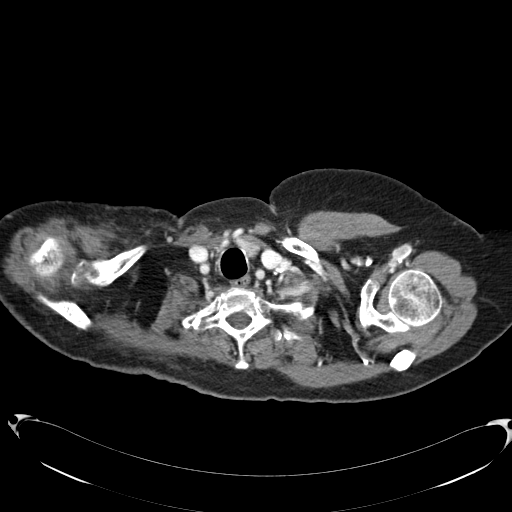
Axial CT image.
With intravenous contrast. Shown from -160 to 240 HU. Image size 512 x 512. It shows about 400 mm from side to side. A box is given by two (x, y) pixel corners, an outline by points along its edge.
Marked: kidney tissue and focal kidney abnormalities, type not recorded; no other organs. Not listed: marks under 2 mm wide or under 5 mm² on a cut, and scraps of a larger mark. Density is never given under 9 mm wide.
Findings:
No kidney is on this slice, which lies roughly 25 cm above the level of the kidneys.